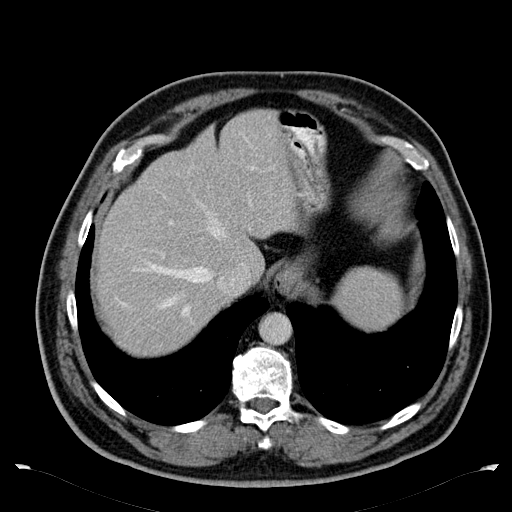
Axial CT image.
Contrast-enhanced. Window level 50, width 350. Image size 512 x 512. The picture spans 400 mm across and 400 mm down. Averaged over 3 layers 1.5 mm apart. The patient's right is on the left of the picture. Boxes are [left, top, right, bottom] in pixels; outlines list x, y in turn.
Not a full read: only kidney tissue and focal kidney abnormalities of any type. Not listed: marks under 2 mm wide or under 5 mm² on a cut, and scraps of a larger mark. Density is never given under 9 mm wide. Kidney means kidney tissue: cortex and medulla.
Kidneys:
No kidney is on this slice, which lies about 3 cm above the level of the kidneys.